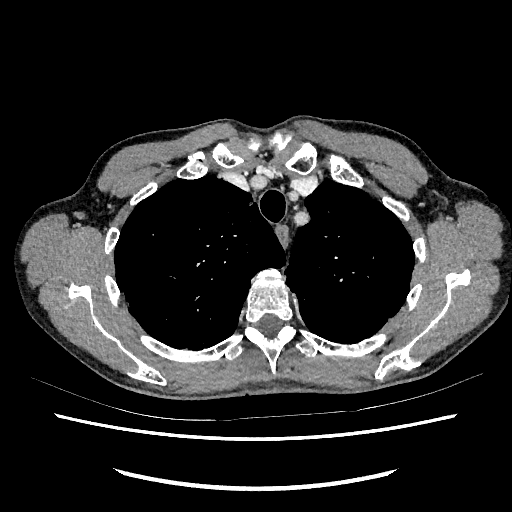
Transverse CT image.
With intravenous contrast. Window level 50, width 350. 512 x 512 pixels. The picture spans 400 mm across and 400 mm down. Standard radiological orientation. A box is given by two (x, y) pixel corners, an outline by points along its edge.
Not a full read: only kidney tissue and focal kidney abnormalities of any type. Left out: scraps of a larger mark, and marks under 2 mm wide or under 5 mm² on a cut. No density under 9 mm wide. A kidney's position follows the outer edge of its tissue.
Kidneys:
The slice lies above the level of the kidneys, by roughly 22 cm; no kidney tissue is cut.